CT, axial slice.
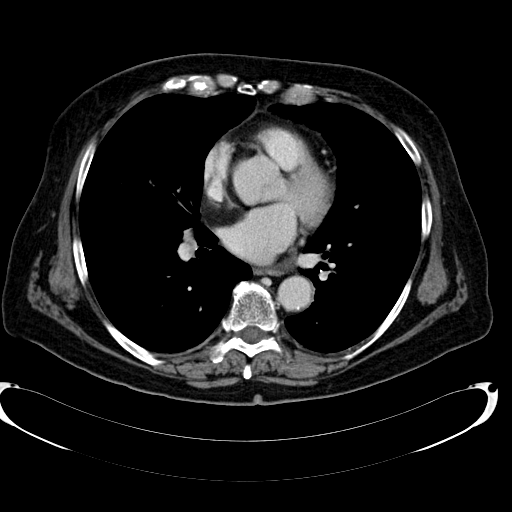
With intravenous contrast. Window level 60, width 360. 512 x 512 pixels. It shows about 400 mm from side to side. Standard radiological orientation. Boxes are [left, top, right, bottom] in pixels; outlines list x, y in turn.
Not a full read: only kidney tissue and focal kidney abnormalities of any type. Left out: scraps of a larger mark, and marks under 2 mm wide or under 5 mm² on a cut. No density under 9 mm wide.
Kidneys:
This slice is roughly 12 cm above the level of the kidneys and shows no kidney.